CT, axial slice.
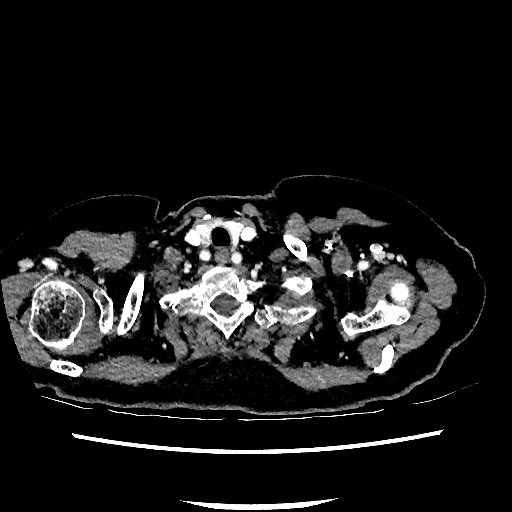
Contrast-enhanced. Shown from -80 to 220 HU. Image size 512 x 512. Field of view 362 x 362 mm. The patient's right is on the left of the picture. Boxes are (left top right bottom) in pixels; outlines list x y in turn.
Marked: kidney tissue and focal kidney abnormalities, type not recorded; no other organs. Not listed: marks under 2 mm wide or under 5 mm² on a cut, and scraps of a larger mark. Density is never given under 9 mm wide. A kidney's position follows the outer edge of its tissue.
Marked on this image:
No kidney is on this slice, which lies about 27 cm above the level of the kidneys.